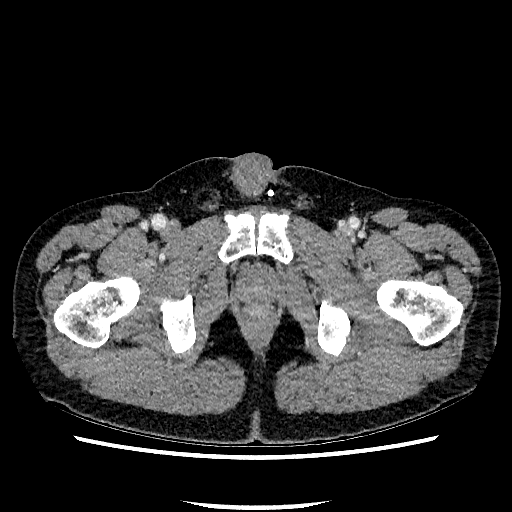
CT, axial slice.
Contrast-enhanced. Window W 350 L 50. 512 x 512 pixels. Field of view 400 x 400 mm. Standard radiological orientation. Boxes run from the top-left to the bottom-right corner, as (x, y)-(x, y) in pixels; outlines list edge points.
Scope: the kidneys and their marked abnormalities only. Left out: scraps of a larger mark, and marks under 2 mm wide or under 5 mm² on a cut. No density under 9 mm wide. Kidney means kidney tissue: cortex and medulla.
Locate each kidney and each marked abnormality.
The slice lies below the level of the kidneys, by about 22 cm; no kidney tissue is cut.